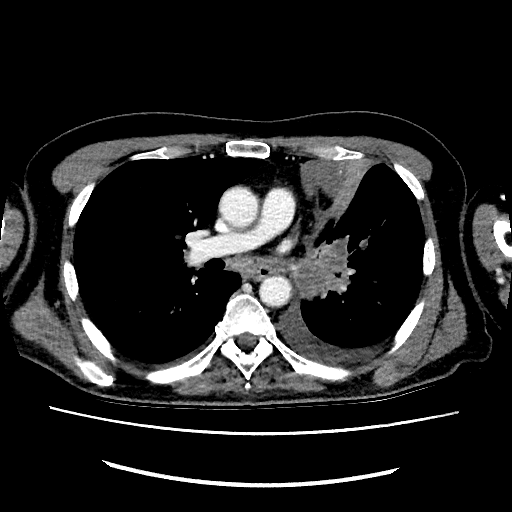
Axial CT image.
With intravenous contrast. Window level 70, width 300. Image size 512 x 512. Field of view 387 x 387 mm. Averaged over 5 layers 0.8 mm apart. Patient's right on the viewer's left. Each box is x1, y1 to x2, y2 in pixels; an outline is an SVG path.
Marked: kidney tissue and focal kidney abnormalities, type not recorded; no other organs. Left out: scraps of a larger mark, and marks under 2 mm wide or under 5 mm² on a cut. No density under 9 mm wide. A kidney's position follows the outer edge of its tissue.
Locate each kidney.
No kidney is on this slice, which lies roughly 16 cm above the level of the kidney.
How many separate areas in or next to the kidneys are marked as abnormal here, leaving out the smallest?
None.